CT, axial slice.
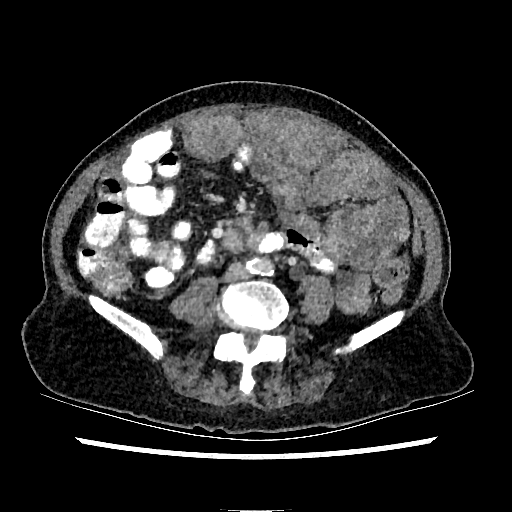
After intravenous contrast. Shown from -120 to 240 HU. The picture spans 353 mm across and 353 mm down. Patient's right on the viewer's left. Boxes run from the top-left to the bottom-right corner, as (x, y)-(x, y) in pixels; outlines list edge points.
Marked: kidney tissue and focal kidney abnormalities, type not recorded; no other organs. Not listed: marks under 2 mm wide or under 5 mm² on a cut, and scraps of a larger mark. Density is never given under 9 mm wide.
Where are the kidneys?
The slice lies below the level of the kidneys, by less than 3 cm; no kidney tissue is cut.
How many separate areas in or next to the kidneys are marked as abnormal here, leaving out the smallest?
None.